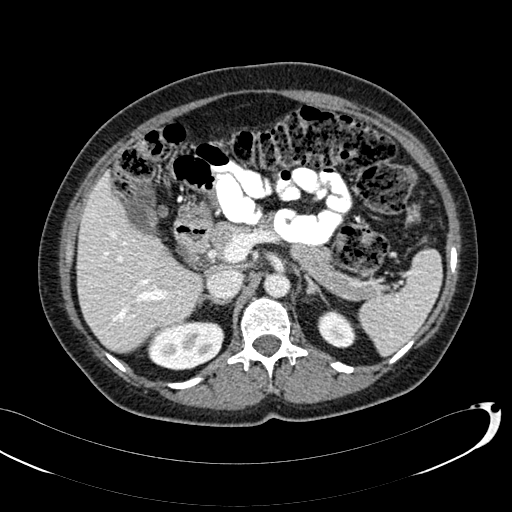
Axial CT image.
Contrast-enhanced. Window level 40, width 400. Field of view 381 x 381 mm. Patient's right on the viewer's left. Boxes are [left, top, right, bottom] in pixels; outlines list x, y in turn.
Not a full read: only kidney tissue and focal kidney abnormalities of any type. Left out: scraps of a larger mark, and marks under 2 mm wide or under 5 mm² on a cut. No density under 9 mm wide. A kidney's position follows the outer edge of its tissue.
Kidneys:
The right renal parenchyma is at [146, 322, 225, 372], at the level of its upper pole. Left kidney tissue: [316, 308, 358, 350], at the level of its upper pole.
No abnormality is recorded in either kidney on this cut.